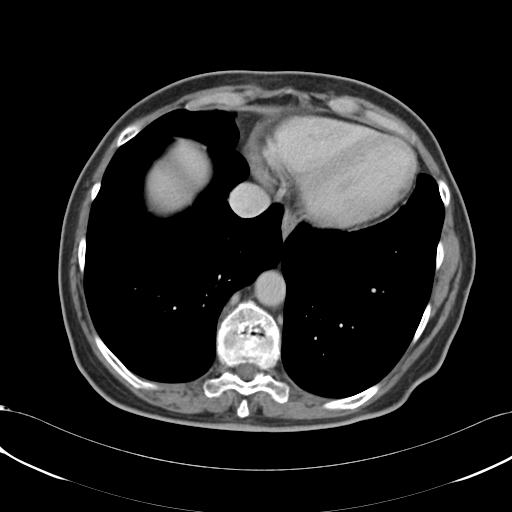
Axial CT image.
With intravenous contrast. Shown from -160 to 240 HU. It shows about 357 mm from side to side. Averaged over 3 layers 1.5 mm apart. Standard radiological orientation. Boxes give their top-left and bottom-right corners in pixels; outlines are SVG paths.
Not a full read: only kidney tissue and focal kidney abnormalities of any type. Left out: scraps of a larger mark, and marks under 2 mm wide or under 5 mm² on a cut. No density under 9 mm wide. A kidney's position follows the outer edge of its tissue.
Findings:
The slice lies above the level of the kidneys, by roughly 8 cm; no kidney tissue is cut.